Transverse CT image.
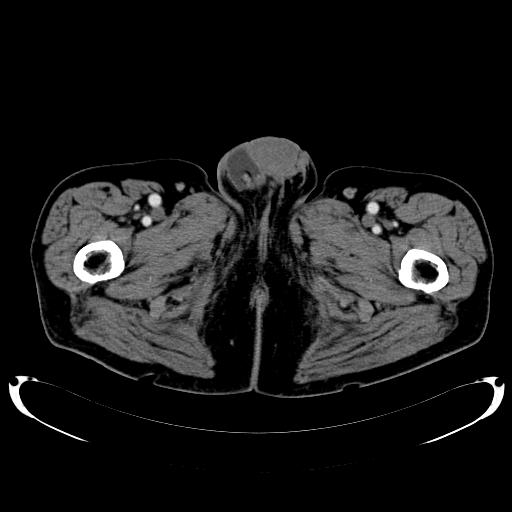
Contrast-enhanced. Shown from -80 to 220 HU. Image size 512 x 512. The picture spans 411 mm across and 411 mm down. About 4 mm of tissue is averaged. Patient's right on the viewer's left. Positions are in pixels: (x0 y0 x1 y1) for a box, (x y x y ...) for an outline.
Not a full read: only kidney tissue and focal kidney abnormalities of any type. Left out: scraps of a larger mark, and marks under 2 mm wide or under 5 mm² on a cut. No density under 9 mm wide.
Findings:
No kidney is on this slice, which lies roughly 23 cm below the level of the kidneys.